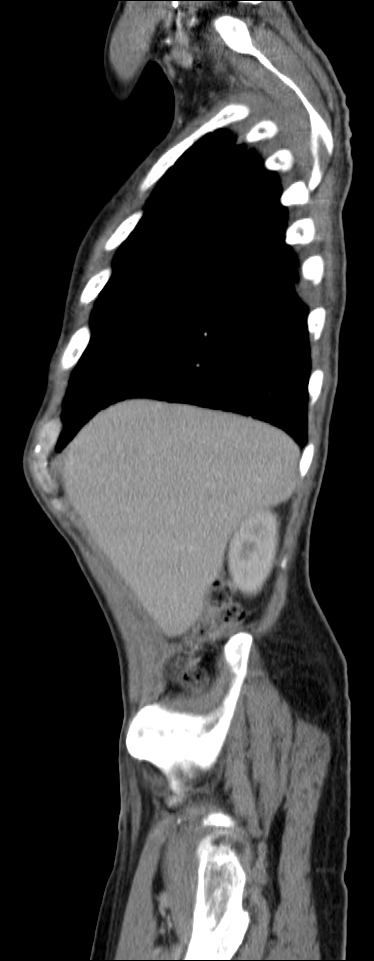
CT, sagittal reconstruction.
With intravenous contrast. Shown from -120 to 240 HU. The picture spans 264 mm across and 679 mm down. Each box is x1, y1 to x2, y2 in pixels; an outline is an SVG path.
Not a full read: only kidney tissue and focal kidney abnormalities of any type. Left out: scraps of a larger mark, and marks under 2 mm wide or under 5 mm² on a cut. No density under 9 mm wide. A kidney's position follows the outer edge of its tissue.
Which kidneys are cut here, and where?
Right kidney tissue: outline M252 512H269L277 516V547L274 562L270 570L271 572L266 578L265 582L254 594H246L237 587L231 577L228 566V553L233 542V537L237 525L243 523L246 520L247 516Z.
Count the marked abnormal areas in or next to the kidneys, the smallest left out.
None.
No focal abnormality is marked in the right kidney on this image.